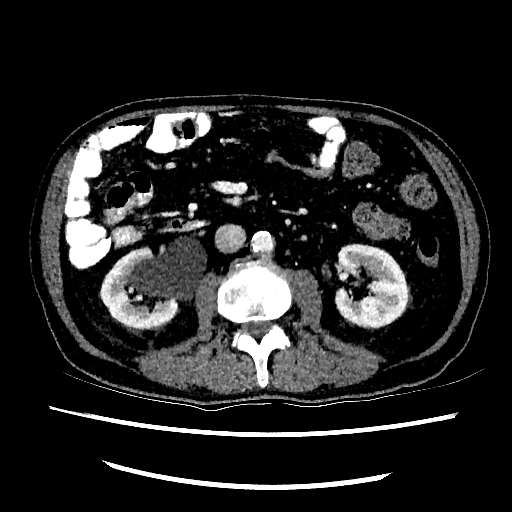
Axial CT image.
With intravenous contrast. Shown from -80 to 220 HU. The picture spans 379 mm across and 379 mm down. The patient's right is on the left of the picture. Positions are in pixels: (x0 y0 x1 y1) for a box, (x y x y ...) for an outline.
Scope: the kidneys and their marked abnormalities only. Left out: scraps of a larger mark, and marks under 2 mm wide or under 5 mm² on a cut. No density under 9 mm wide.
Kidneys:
Right kidney tissue: outline (146 247 150 250 151 258 144 262 142 265 135 267 130 276 127 278 126 285 124 286 124 292 126 293 128 302 131 304 146 305 147 307 152 309 155 306 155 304 157 304 159 301 173 300 177 305 177 312 176 315 163 326 155 328 134 328 124 326 121 322 116 320 111 315 107 306 101 299 101 286 103 285 103 282 107 274 111 271 113 266 120 259 125 257 131 251 142 249). Left kidney tissue: outline (347 245 363 245 377 247 378 249 386 251 400 266 408 286 408 304 405 308 405 311 392 323 377 328 358 326 357 324 351 323 349 320 347 320 336 307 335 295 339 289 346 290 349 293 349 295 353 297 354 300 358 301 362 300 365 297 374 295 374 293 369 288 369 285 374 280 374 277 373 274 366 267 362 266 359 268 358 272 349 272 339 262 339 251 342 247).
No lesion is recorded in either kidney on this cut.